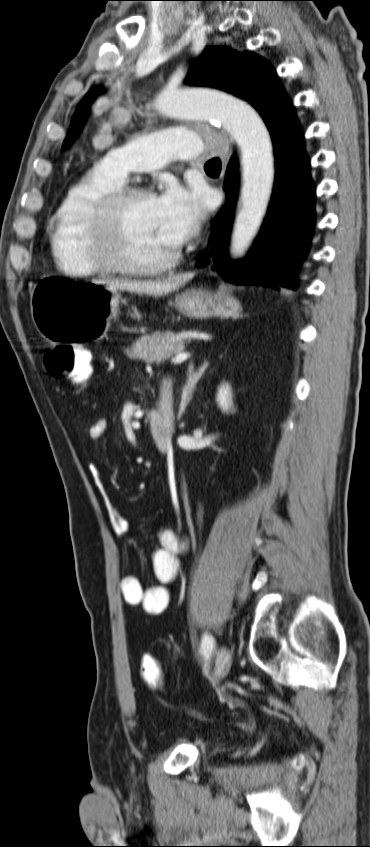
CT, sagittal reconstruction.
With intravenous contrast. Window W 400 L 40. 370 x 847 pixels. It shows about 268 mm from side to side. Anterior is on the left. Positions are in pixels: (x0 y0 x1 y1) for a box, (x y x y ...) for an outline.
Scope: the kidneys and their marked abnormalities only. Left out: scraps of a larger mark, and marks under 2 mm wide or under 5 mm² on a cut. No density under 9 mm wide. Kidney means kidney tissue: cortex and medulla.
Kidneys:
Left kidney (214 381 235 414).
No focal abnormality is marked in the left kidney on this image.